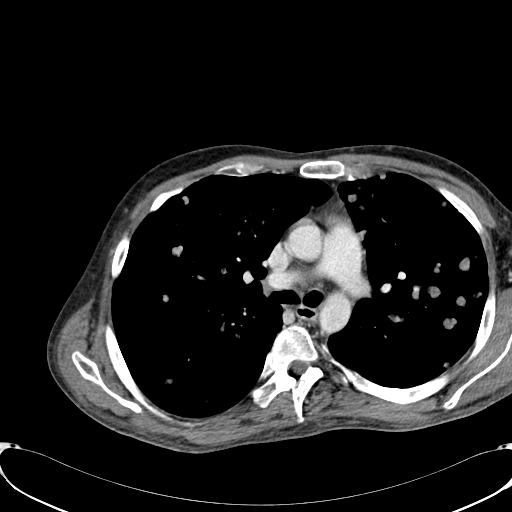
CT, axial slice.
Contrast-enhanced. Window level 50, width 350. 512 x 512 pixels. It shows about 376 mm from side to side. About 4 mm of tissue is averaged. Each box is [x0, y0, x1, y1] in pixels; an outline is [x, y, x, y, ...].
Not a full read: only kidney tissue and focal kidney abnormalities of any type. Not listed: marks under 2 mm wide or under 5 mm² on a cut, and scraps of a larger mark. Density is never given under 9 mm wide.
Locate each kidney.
The slice lies above the level of the kidneys, by roughly 17 cm; no kidney tissue is cut.
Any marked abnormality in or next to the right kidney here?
No.
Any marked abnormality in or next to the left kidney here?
No.